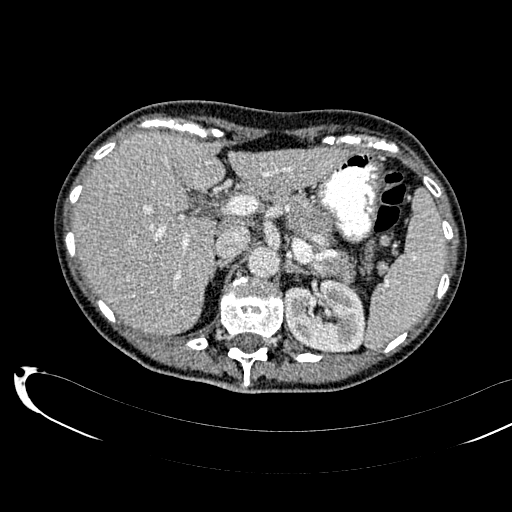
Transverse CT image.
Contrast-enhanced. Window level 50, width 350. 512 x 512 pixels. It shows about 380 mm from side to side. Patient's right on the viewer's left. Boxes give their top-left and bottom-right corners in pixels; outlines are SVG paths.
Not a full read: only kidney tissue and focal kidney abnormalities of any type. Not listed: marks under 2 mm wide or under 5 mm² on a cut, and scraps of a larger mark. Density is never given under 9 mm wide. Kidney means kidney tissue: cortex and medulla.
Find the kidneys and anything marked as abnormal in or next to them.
The right kidney ends at about this level. Left kidney x1=282 y1=278 x2=367 y2=354; the slice crosses its interpolar region.
No focal abnormality is recorded in the left kidney on this cut.